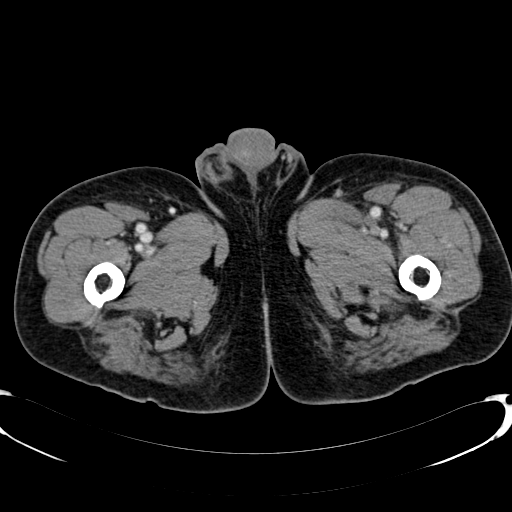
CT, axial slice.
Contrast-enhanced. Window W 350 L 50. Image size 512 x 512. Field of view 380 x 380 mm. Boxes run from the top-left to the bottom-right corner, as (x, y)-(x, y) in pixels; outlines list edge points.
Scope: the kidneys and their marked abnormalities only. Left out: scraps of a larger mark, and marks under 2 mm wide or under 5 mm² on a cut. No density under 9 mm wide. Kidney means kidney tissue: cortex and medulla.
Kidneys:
No kidney is on this slice, which lies about 26 cm below the level of the kidneys.